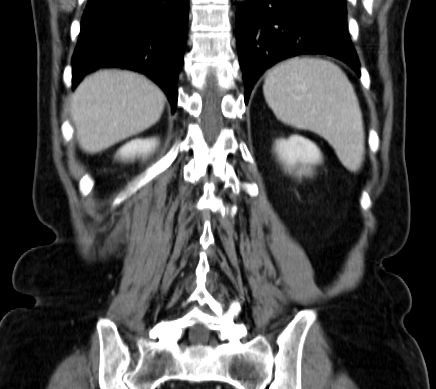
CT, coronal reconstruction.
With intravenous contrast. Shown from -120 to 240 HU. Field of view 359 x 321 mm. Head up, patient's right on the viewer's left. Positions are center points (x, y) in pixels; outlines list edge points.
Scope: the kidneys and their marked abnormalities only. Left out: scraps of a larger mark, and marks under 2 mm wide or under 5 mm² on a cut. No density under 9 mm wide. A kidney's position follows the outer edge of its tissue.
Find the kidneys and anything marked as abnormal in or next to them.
Right kidney tissue: outline (137, 139) (142, 140) (156, 139) (157, 140) (157, 146) (155, 151) (148, 158) (145, 160) (140, 160) (138, 158) (137, 158) (135, 160) (126, 160) (117, 155) (118, 150) (122, 146) (124, 146) (128, 142). Left kidney tissue: outline (291, 135) (301, 135) (314, 142) (321, 153) (320, 162) (318, 164) (311, 166) (308, 169) (308, 171) (299, 171) (297, 167) (294, 167) (292, 169) (286, 167) (286, 165) (280, 160) (279, 156) (276, 153) (276, 142) (280, 139) (286, 139).
No focal abnormality is marked in either kidney on this image.